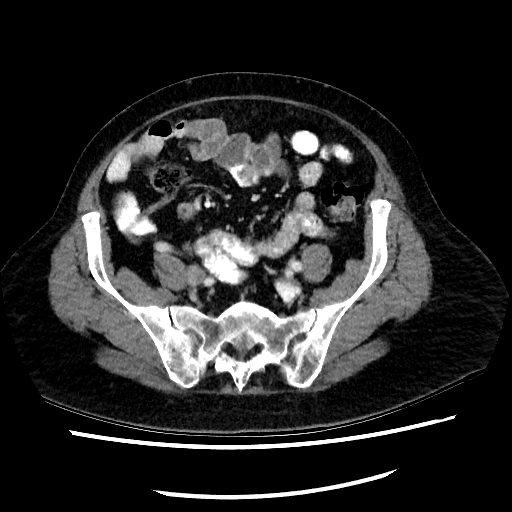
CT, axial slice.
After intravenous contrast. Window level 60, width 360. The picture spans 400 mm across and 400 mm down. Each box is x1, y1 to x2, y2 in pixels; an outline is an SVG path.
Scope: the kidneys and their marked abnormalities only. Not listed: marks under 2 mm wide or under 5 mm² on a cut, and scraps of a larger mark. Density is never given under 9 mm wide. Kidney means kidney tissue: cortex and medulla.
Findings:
The slice lies below the level of the kidneys, by about 5 cm; no kidney tissue is cut.